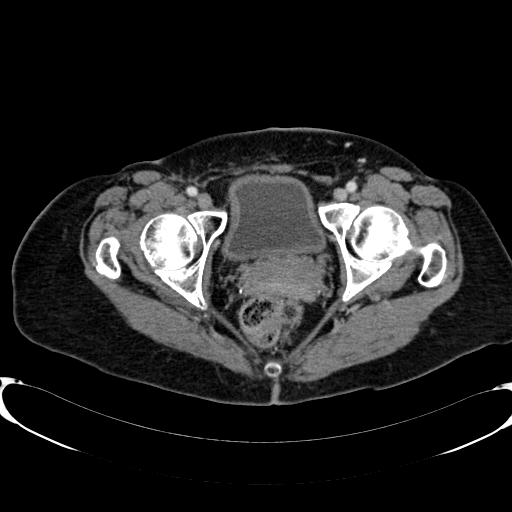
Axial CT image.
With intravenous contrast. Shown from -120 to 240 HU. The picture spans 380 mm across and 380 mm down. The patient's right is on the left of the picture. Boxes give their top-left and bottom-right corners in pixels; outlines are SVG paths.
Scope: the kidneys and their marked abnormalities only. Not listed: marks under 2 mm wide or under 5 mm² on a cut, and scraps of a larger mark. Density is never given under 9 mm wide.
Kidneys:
No kidney is on this slice, which lies roughly 16 cm below the level of the kidneys.